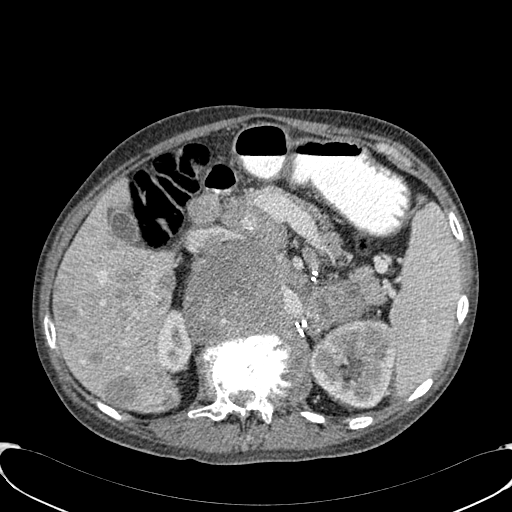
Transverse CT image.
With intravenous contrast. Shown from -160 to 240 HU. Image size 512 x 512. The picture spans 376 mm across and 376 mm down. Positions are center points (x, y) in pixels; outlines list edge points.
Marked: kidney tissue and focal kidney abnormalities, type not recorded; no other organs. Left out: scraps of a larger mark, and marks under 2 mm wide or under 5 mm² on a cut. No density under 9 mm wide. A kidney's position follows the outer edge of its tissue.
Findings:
Right kidney tissue: outline (172, 311) (176, 311) (183, 319) (190, 340) (189, 360) (182, 370) (166, 369) (161, 366) (158, 362) (158, 347) (160, 343) (161, 331) (167, 318); the slice crosses its upper pole. Left kidney tissue: outline (368, 322) (382, 323) (394, 332) (396, 338) (394, 364) (391, 381) (381, 400) (376, 405) (370, 407) (357, 407) (334, 397) (322, 388) (311, 368) (311, 359) (313, 351) (314, 352) (317, 347) (323, 343) (332, 332) (351, 324).
No focal abnormality is marked in either kidney on this image.